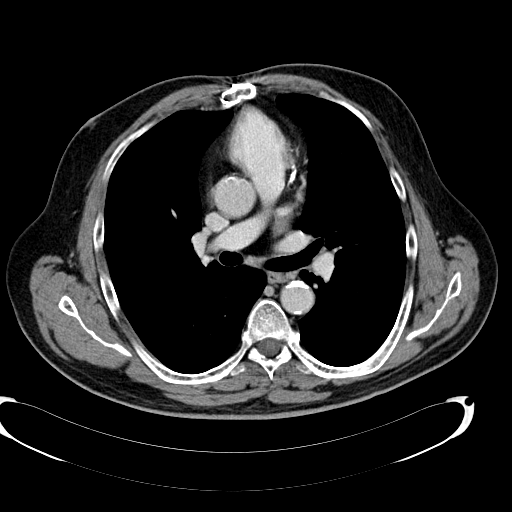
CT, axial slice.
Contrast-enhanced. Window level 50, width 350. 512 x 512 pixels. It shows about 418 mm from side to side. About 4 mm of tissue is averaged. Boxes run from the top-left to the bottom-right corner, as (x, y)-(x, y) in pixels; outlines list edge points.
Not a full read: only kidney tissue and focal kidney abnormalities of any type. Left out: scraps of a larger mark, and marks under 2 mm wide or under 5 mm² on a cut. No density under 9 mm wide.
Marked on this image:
This slice is about 16 cm above the level of the kidneys and shows no kidney.